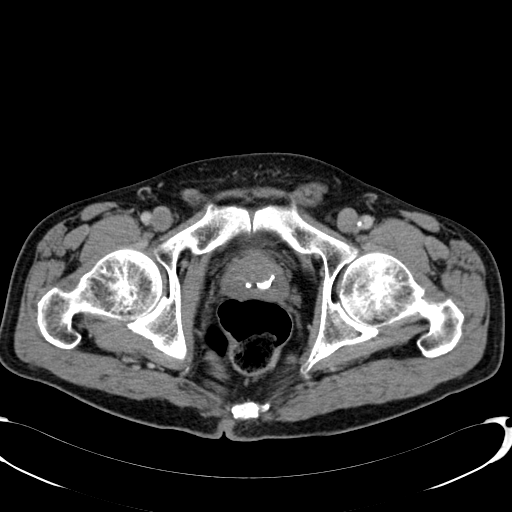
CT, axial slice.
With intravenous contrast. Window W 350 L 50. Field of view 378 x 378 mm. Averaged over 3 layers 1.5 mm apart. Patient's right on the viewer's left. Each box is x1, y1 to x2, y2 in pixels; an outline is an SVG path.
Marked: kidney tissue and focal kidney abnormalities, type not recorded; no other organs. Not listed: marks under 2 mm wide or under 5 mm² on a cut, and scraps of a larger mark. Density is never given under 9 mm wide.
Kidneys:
This slice is about 15 cm below the level of the kidneys and shows no kidney.